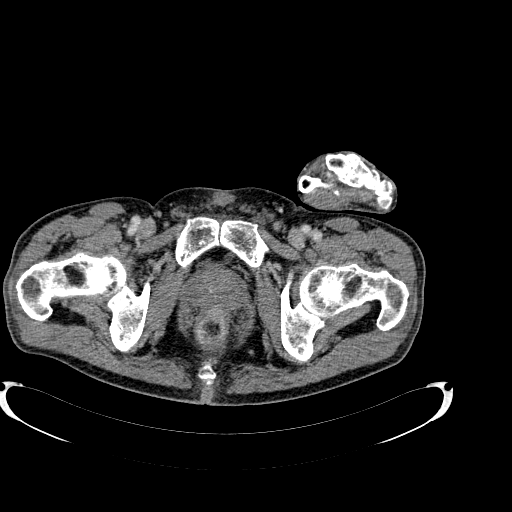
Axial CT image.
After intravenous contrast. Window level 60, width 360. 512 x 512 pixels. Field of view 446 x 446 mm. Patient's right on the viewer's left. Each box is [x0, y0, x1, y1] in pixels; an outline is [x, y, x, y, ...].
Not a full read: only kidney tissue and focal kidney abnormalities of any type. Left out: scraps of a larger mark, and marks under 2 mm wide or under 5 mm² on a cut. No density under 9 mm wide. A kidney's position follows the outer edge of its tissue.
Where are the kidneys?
No kidney is on this slice, which lies about 18 cm below the level of the kidneys.
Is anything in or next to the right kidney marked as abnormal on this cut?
No.
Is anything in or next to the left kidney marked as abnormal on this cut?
No.